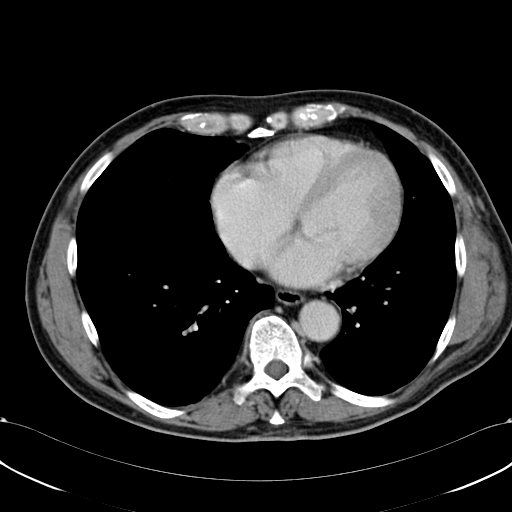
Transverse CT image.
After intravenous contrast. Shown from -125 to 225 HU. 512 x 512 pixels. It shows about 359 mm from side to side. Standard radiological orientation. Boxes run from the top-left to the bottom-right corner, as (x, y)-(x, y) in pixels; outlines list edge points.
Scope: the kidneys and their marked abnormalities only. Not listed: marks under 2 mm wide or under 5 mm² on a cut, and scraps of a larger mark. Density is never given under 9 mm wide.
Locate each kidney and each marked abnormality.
This slice is roughly 10 cm above the level of the kidneys and shows no kidney.